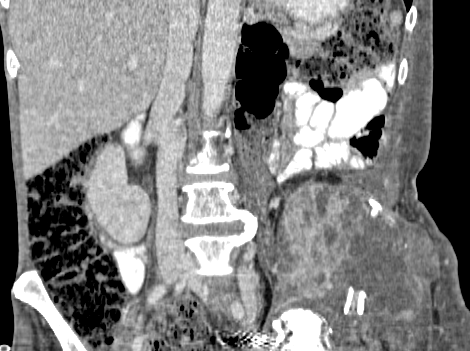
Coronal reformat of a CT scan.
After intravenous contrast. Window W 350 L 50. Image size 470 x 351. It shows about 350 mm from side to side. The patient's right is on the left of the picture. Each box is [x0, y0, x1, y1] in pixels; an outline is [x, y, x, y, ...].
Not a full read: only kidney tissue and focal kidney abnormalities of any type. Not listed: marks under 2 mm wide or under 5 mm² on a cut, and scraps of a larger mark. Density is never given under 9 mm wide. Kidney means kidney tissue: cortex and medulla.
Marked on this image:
The right renal parenchyma is at [86, 145, 153, 244]. The left kidney is not seen on this cut.
No focal abnormality is marked in the right kidney on this image.